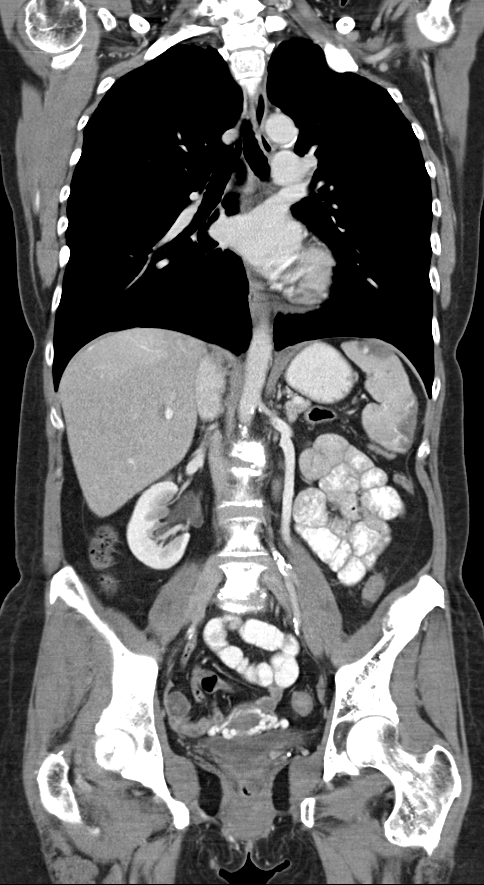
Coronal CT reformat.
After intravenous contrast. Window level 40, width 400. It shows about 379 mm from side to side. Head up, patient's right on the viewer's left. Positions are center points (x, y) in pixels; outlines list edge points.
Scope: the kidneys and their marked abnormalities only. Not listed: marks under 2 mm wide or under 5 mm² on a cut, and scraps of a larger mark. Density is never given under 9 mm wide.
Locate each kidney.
Right kidney tissue: outline (165, 480) (171, 480) (176, 485) (177, 491) (172, 502) (159, 517) (152, 532) (152, 535) (158, 544) (169, 544) (175, 538) (184, 533) (189, 534) (189, 541) (184, 550) (184, 553) (177, 563) (169, 568) (158, 569) (150, 567) (139, 560) (129, 544) (127, 533) (129, 530) (132, 516) (142, 496) (156, 484). The left kidney is not seen on this cut.
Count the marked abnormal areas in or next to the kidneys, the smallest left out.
None.
No focal abnormality is marked in the right kidney on this image.